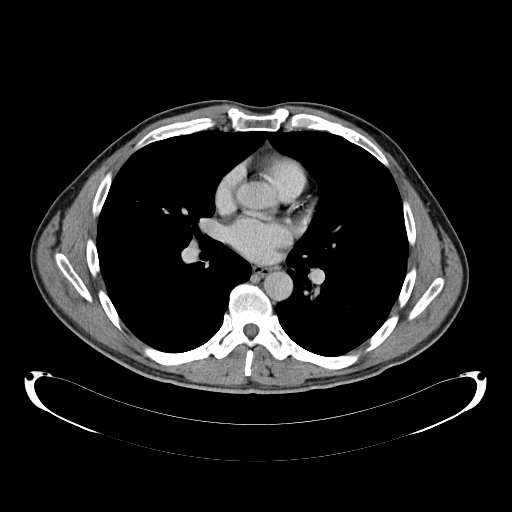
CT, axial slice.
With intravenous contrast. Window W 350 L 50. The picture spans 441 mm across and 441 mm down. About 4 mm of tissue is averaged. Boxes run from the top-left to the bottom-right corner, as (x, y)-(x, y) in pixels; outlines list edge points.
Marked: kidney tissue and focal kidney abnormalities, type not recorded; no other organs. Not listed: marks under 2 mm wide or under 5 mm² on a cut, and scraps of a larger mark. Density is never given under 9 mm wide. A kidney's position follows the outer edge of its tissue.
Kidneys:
No kidney is on this slice, which lies about 14 cm above the level of the kidneys.